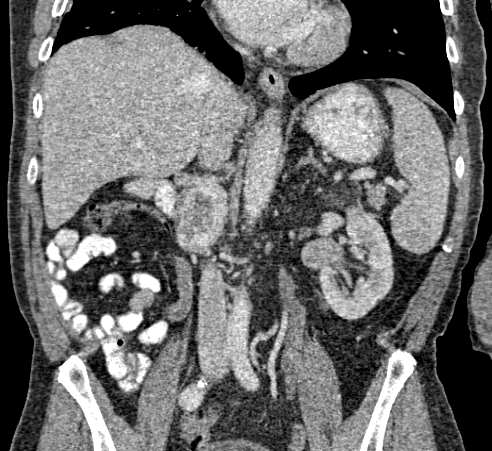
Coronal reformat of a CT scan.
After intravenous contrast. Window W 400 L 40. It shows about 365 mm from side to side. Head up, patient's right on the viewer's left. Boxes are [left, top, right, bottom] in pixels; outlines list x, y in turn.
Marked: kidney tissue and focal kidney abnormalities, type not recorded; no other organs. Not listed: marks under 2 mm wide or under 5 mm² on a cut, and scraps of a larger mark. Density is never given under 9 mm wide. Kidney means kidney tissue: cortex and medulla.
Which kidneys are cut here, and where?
Right kidney tissue: outline [202, 174, 211, 175, 217, 179, 219, 182, 218, 184, 226, 190, 228, 211, 218, 242, 210, 248, 209, 252, 195, 253, 181, 248, 182, 246, 178, 241, 177, 219, 180, 211, 181, 197, 183, 193, 186, 190, 190, 189, 191, 183, 199, 175], as outlined; it is close to the midline and possibly not kidney. Left kidney tissue: outline [350, 209, 356, 209, 363, 213, 371, 215, 383, 228, 391, 247, 394, 268, 394, 279, 392, 282, 392, 286, 386, 297, 378, 302, 373, 309, 369, 311, 365, 316, 354, 321, 347, 320, 339, 316, 328, 305, 320, 285, 320, 273, 325, 268, 331, 267, 337, 273, 336, 279, 339, 288, 349, 297, 351, 297, 360, 282, 367, 277, 369, 269, 368, 258, 363, 253, 356, 251, 349, 241, 346, 222, 348, 219, 348, 211].
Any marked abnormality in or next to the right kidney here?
No. The right kidney shows no marked lesion here.
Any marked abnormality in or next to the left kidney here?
No. The left kidney shows no marked lesion here.